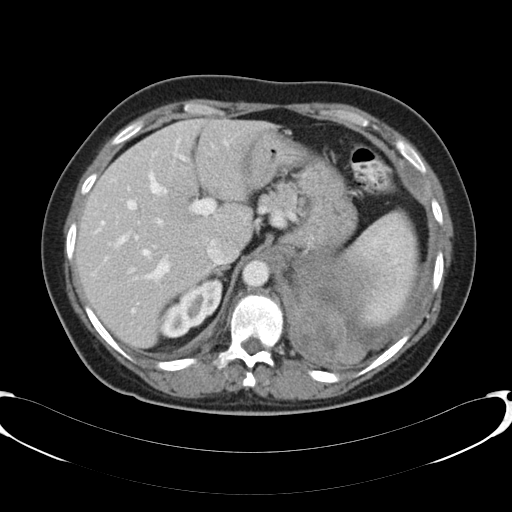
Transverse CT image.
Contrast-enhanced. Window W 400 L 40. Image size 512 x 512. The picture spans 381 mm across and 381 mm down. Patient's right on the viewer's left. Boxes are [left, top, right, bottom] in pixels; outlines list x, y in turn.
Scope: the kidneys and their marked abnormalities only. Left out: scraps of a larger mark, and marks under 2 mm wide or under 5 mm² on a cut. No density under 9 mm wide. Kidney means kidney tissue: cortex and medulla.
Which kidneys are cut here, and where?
Right kidney [160, 278, 223, 340]; the slice crosses its upper pole. The left kidney is not seen on this cut.
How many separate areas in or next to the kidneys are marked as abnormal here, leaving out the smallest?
None.
No focal lesion is recorded in the right kidney on this cut.